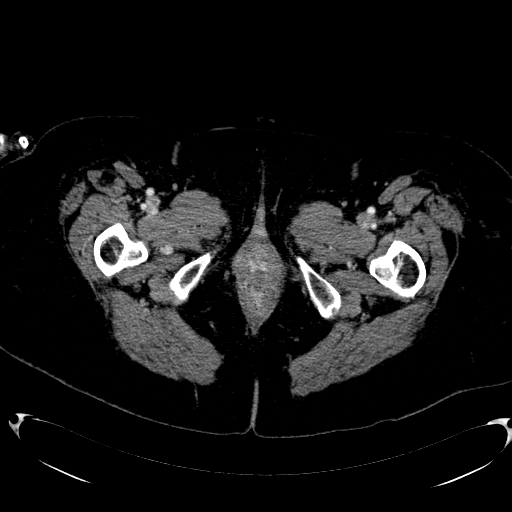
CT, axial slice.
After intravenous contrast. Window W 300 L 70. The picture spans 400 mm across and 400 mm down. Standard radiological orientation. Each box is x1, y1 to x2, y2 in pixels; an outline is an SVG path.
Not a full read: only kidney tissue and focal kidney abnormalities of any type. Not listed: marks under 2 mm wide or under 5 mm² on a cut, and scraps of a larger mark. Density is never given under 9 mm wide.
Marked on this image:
No kidney is on this slice, which lies roughly 19 cm below the level of the kidneys.